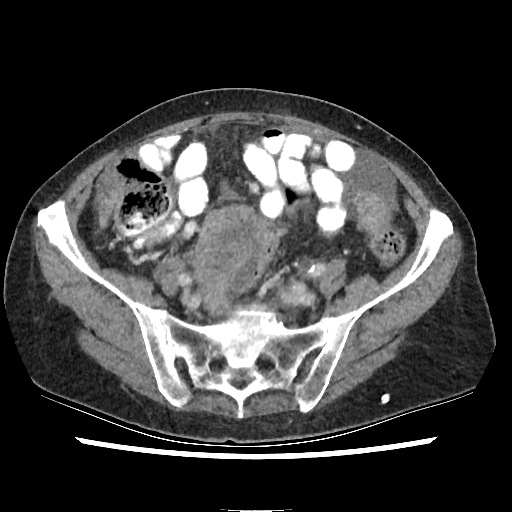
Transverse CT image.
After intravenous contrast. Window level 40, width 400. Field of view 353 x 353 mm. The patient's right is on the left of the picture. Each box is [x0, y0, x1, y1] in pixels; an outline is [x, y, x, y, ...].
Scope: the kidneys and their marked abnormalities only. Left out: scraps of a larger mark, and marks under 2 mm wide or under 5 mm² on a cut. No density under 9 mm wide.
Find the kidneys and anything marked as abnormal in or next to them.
The slice lies below the level of the kidneys, by roughly 7 cm; no kidney tissue is cut.